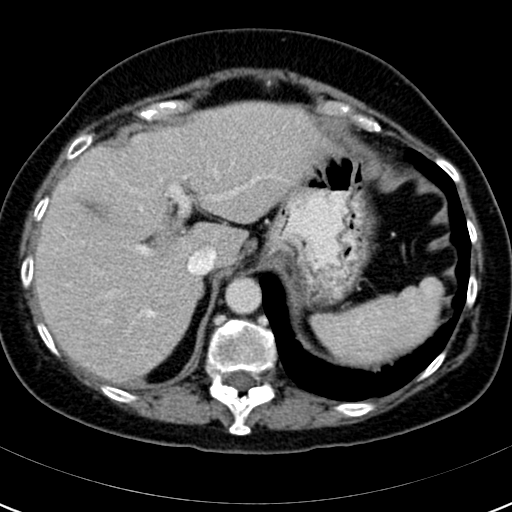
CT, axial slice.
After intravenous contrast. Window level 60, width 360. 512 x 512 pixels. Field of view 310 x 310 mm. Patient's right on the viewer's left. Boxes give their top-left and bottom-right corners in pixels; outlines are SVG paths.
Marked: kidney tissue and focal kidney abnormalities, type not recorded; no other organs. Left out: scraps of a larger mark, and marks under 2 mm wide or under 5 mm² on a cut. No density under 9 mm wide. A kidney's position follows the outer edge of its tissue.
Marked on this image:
No kidney is on this slice, which lies less than 3 cm above the level of the kidneys.